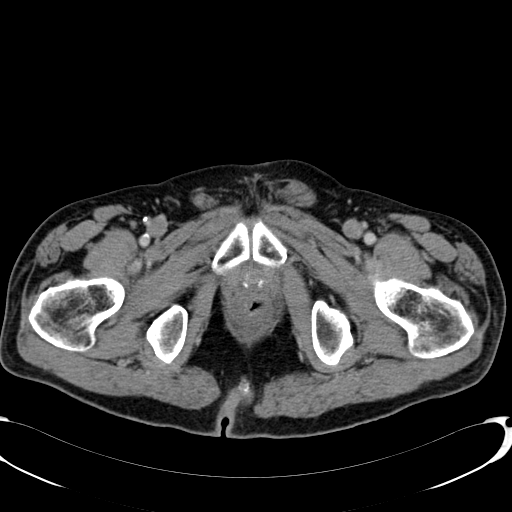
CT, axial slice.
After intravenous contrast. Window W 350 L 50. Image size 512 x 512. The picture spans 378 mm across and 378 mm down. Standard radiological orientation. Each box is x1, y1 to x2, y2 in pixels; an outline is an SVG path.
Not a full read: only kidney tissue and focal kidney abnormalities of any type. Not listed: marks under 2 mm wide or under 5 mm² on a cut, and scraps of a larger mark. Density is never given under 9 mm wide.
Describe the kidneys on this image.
No kidney is on this slice, which lies roughly 17 cm below the level of the kidneys.